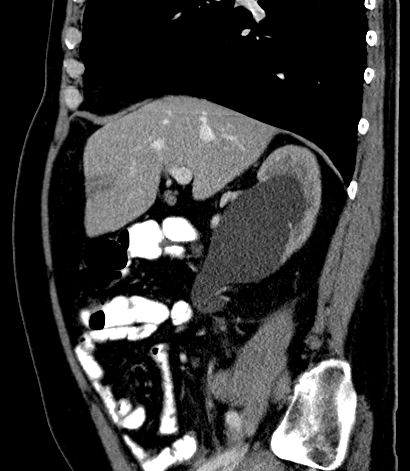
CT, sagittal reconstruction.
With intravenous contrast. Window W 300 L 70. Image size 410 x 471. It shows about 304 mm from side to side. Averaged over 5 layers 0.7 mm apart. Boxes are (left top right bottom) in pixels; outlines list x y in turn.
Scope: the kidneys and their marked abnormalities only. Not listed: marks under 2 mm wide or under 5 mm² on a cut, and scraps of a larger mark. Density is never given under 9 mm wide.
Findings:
Right kidney tissue: outline (285 145 300 145 307 148 315 154 321 173 321 205 318 210 318 218 313 224 311 232 306 241 300 248 291 255 286 255 289 229 301 218 308 206 308 200 305 193 304 185 293 176 287 174 279 175 266 181 261 181 258 179 260 169 268 156 276 148).
No focal lesion is recorded in the right kidney on this cut.